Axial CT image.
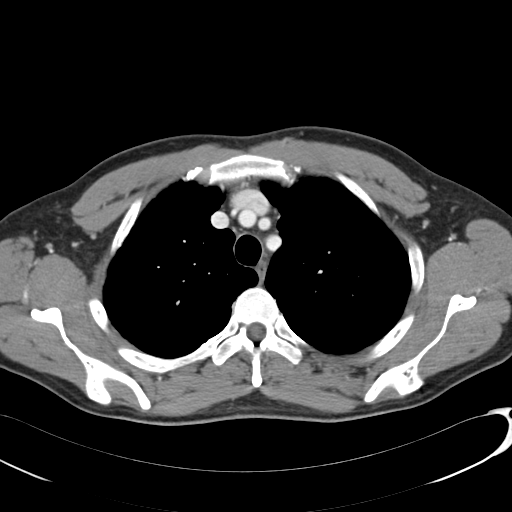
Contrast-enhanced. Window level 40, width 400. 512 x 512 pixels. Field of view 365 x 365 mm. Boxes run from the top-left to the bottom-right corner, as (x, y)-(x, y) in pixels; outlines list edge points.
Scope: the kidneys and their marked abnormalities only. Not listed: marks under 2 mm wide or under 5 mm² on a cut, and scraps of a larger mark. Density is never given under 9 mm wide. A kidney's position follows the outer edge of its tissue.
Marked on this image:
The slice lies above the level of the kidneys, by roughly 23 cm; no kidney tissue is cut.